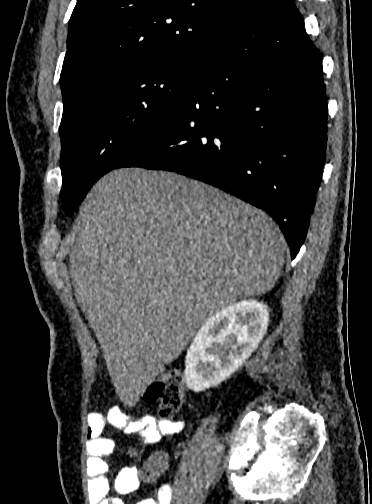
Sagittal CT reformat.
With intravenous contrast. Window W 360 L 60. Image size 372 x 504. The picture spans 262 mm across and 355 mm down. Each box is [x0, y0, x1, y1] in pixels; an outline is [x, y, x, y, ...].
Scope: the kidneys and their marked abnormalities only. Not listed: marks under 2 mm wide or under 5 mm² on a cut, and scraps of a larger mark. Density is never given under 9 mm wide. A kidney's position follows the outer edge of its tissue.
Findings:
The right renal parenchyma is at [183, 299, 271, 392].
No focal abnormality is marked in the right kidney on this image.